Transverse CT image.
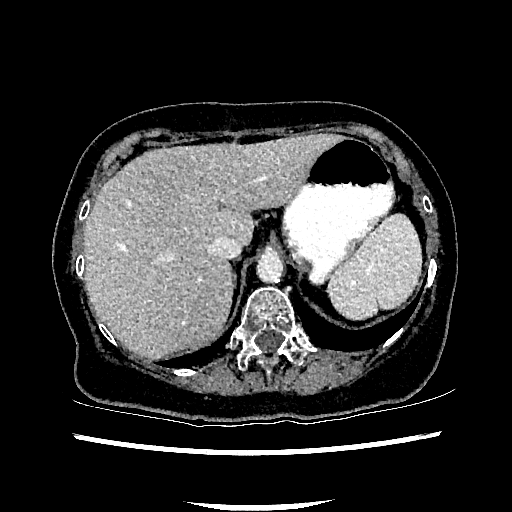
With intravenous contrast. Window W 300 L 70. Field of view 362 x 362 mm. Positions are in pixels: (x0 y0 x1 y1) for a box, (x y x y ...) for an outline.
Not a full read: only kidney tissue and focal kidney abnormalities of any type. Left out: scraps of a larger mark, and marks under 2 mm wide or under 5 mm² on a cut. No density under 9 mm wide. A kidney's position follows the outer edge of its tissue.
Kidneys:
This slice is less than 3 cm above the level of the kidneys and shows no kidney.